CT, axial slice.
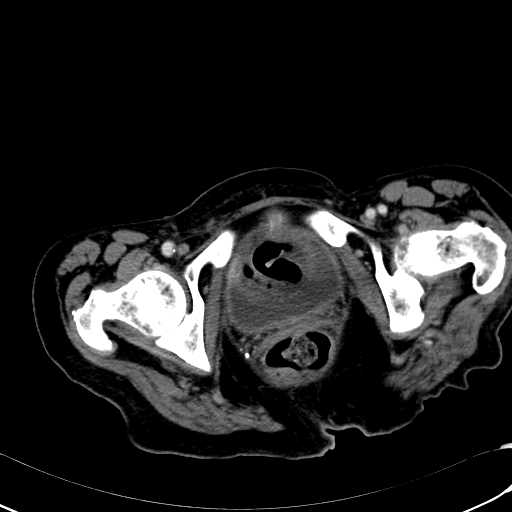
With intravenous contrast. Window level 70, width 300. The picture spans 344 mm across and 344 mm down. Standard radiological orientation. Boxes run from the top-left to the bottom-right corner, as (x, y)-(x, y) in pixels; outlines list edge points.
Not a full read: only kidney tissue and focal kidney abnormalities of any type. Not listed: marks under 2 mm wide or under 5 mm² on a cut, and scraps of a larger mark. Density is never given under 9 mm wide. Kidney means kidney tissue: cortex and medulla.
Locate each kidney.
This slice is about 18 cm below the level of the kidneys and shows no kidney.
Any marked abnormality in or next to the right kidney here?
No.
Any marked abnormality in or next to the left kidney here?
No.